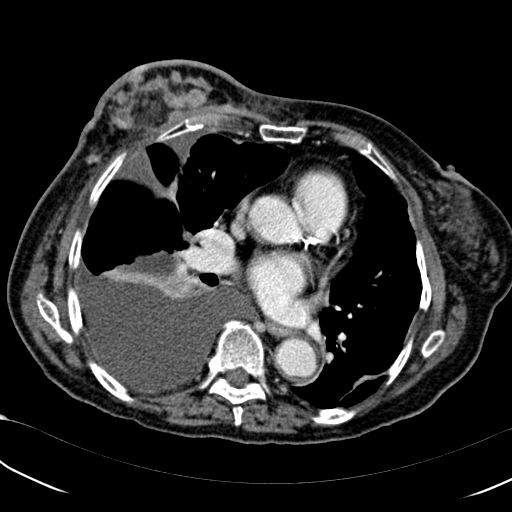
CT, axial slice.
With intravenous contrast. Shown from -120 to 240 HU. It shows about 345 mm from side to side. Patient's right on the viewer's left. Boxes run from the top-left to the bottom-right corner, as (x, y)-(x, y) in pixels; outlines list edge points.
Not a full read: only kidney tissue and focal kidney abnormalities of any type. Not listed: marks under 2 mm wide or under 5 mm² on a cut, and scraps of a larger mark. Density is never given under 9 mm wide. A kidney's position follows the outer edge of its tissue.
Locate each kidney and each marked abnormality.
This slice is about 11 cm above the level of the kidney and shows no kidney.